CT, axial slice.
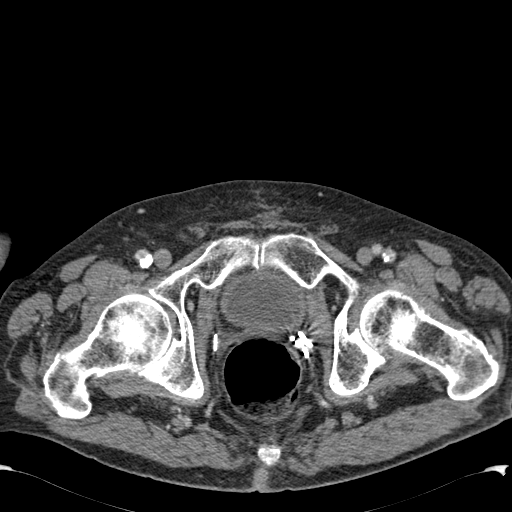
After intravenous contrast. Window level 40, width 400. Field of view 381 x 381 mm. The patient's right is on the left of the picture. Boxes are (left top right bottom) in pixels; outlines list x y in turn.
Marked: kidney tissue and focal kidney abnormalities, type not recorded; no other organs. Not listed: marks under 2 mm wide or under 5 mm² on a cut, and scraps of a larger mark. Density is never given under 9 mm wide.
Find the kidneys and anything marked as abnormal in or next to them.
This slice is about 20 cm below the level of the kidneys and shows no kidney.